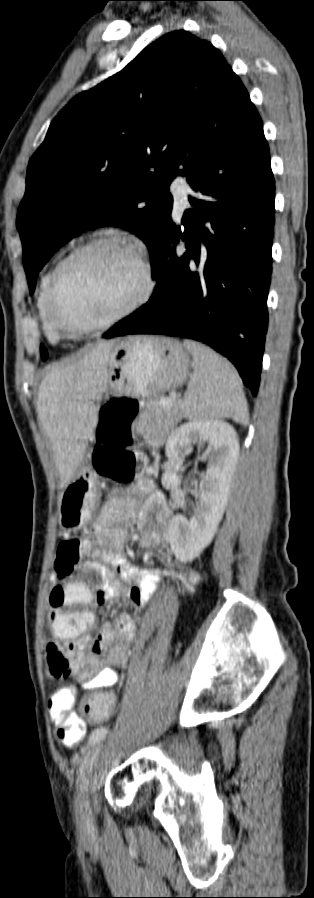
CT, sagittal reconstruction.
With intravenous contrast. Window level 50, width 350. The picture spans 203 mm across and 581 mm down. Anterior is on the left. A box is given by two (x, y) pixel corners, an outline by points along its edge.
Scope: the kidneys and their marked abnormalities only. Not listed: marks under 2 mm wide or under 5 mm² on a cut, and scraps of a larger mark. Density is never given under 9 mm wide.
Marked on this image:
Left kidney (159, 418)-(241, 567).
The left kidney shows no marked focal lesion here.